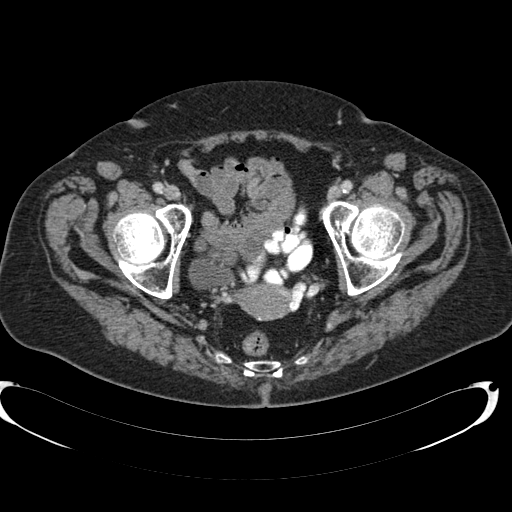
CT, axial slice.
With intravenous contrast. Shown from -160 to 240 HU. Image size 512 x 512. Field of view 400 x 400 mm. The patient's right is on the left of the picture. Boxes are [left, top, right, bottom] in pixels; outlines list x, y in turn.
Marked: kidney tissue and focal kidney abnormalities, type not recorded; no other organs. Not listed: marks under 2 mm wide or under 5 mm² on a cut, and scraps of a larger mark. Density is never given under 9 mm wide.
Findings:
This slice is roughly 12 cm below the level of the kidneys and shows no kidney.